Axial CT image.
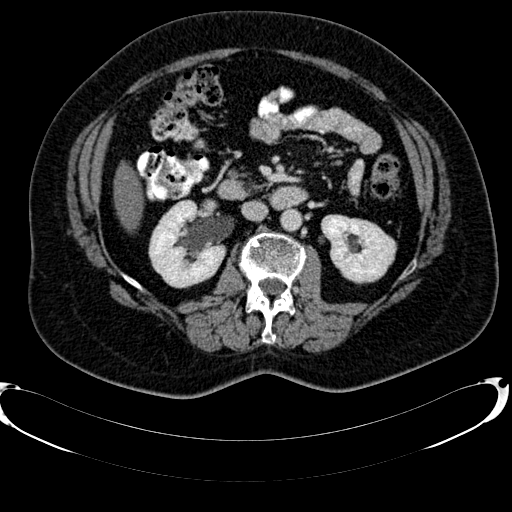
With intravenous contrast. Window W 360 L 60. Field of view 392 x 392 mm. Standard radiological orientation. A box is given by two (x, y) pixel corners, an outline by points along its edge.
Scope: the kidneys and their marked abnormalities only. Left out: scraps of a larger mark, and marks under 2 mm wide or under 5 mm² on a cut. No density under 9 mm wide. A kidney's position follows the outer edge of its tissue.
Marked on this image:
Right kidney tissue: in two parts, outline (184, 200) (192, 200) (196, 204) (196, 215) (193, 219) (187, 221) (184, 224) (182, 229) (183, 236) (178, 241) (177, 243) (182, 248) (185, 258) (191, 262) (195, 259) (198, 254) (204, 251) (206, 249) (205, 248) (210, 248) (217, 245) (223, 245) (222, 246) (225, 248) (225, 255) (220, 263) (220, 266) (218, 266) (216, 271) (210, 277) (200, 282) (178, 288) (172, 287) (168, 284) (166, 280) (154, 270) (152, 263) (150, 261) (149, 244) (152, 233) (154, 233) (161, 219) (174, 205) and (203, 198)-(219, 214), at the level of its middle third. Left kidney tissue: outline (331, 214) (338, 214) (348, 218) (366, 220) (379, 226) (380, 229) (393, 239) (394, 242) (395, 241) (395, 259) (389, 265) (386, 272) (383, 275) (372, 281) (355, 281) (347, 278) (341, 273) (330, 257) (330, 251) (333, 247) (321, 229) (323, 219).
No abnormality is recorded in either kidney on this cut.